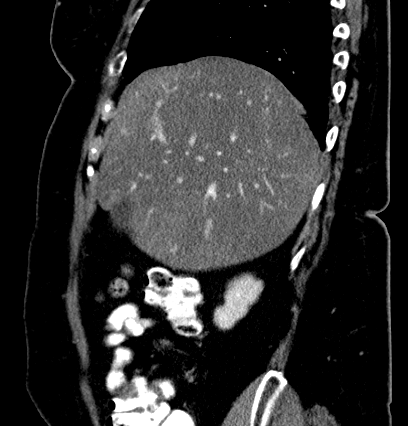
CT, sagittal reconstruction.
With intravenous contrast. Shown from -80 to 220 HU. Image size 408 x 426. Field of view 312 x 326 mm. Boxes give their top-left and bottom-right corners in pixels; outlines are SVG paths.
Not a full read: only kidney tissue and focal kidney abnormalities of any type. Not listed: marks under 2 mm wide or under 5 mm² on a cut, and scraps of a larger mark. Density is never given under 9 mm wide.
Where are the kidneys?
Right kidney x1=213 y1=274 x2=266 y2=331.
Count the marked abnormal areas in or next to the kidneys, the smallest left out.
None.
No focal abnormality is marked in the right kidney on this image.